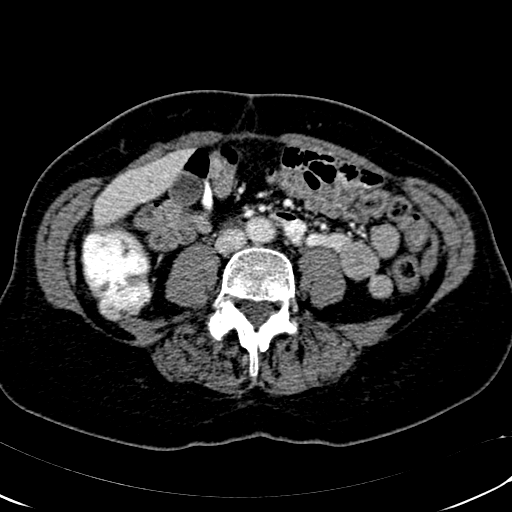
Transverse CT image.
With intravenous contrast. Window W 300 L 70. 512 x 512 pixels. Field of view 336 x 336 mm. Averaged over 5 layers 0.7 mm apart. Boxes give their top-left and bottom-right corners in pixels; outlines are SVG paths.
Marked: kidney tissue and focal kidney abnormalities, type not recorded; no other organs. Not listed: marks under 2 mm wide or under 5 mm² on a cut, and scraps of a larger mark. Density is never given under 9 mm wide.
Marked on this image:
This slice is less than 3 cm below the level of the kidneys and shows no kidney.